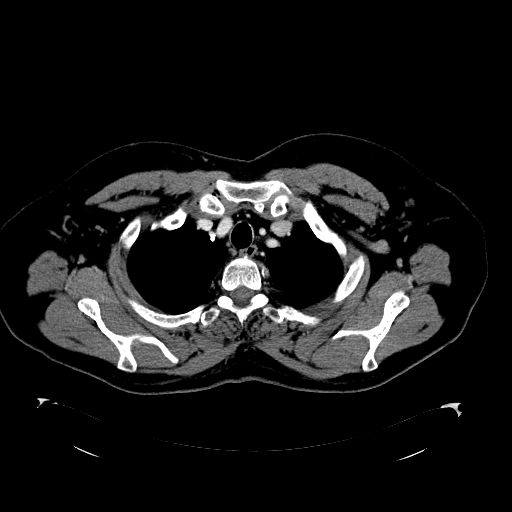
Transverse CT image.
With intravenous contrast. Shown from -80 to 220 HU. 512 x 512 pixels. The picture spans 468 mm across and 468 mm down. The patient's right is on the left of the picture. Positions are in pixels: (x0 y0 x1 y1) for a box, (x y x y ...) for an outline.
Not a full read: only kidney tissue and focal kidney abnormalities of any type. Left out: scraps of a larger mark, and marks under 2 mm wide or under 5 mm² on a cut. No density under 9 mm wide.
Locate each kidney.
The slice lies above the level of the kidneys, by roughly 24 cm; no kidney tissue is cut.
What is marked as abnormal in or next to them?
None.